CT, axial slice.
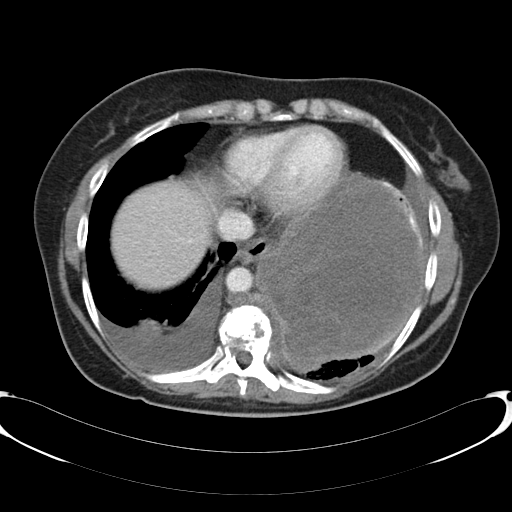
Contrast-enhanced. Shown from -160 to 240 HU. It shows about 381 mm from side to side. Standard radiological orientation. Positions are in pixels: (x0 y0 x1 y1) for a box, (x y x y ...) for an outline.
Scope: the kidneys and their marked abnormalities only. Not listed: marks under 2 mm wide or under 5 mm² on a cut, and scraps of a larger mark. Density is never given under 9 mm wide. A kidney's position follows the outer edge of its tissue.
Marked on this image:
The slice lies above the level of the kidneys, by about 4 cm; no kidney tissue is cut.